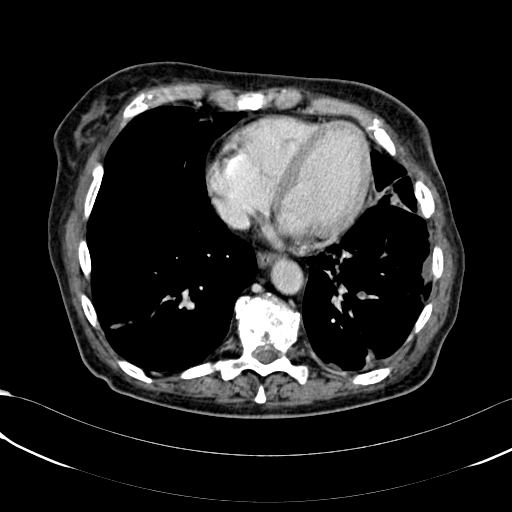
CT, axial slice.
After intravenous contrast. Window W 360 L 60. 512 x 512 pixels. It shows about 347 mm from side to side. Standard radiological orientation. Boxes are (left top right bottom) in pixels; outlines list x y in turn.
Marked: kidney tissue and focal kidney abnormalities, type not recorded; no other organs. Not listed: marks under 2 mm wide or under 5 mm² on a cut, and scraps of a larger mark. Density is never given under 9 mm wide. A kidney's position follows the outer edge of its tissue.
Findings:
This slice is about 5 cm above the level of the kidneys and shows no kidney.